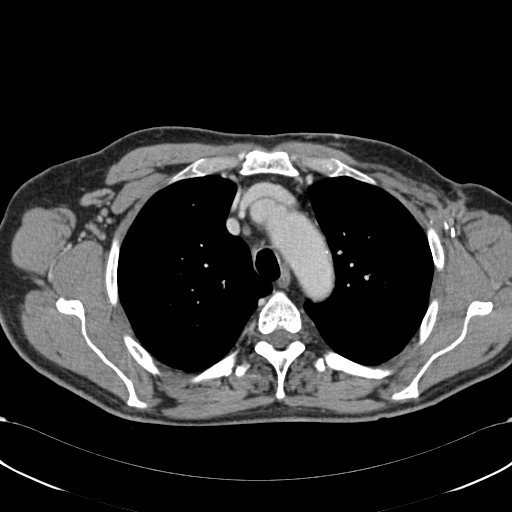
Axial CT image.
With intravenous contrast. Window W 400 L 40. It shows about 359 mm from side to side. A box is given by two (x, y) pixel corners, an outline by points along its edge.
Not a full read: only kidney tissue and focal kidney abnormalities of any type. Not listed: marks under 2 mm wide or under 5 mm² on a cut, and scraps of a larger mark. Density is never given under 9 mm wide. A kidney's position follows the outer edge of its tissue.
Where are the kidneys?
The slice lies above the level of the kidneys, by about 22 cm; no kidney tissue is cut.
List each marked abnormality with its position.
None.